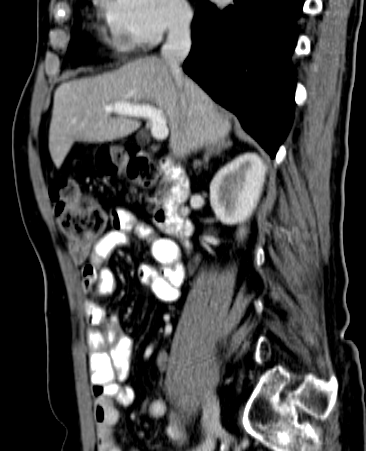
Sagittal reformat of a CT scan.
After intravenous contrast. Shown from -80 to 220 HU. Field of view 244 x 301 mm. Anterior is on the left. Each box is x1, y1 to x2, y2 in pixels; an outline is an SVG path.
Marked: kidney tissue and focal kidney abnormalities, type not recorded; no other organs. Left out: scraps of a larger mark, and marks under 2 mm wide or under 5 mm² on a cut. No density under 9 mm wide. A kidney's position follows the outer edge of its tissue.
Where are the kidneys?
Right kidney tissue: outline M245 153H258L262 156L266 166L263 188L256 208L248 220L244 223H237L233 225L226 224L221 222L216 217L213 210L210 201V185L214 177L224 166H226L237 157Z.
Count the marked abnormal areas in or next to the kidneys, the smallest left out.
None.
No abnormality is recorded in the right kidney on this cut.